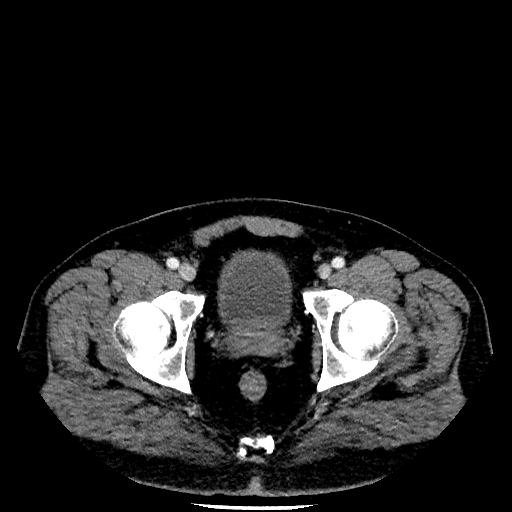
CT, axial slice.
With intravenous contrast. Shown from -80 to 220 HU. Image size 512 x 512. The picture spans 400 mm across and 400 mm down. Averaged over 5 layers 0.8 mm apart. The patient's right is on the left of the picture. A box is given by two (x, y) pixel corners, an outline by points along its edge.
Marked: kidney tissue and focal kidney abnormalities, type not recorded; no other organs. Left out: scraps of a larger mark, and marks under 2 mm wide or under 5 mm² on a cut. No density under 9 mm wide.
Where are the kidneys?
No kidney is on this slice, which lies roughly 15 cm below the level of the kidney.
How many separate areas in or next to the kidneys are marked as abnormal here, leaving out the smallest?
None.